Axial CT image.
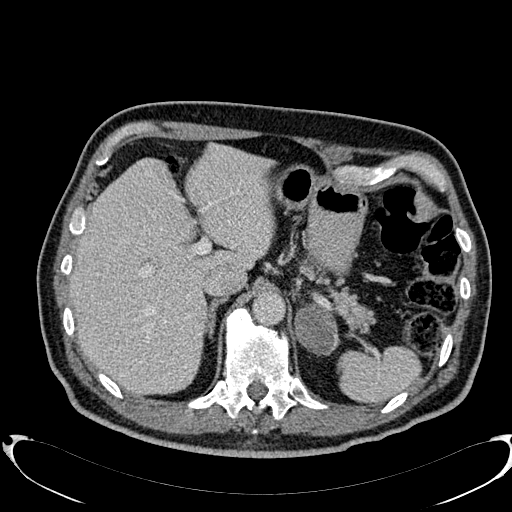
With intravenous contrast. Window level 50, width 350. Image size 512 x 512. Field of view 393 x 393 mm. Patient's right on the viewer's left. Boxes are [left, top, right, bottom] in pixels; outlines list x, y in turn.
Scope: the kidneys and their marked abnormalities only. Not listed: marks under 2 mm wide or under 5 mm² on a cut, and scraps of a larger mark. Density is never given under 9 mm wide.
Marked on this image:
The slice lies above the level of the kidneys, by less than 3 cm; no kidney tissue is cut.